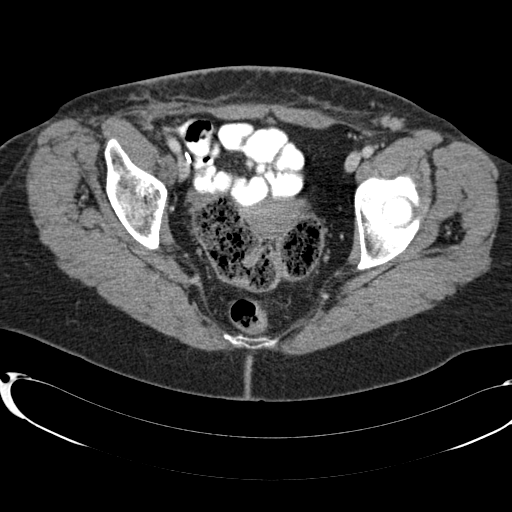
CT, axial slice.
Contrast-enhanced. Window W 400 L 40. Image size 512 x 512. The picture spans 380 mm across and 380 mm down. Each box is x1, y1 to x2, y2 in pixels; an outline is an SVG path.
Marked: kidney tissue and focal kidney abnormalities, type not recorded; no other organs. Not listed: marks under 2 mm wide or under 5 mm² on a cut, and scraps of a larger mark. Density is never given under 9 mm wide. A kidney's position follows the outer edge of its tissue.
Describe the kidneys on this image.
This slice is roughly 11 cm below the level of the kidneys and shows no kidney.